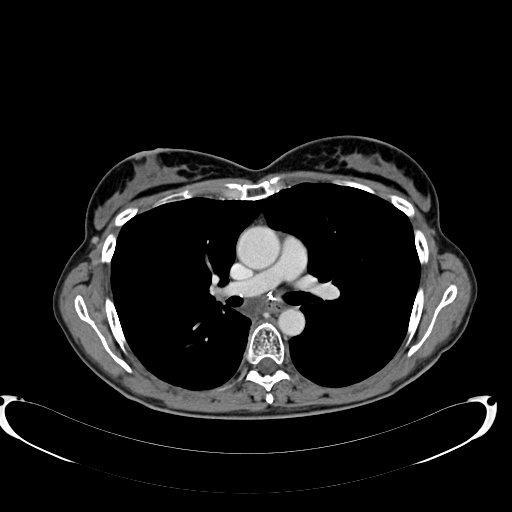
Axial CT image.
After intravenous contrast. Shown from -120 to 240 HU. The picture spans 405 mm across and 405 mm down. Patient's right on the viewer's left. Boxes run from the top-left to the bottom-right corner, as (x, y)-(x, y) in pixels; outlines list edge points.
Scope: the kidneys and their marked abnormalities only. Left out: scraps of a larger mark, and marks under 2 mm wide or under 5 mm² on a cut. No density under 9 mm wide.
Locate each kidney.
The slice lies above the level of the kidney, by roughly 15 cm; no kidney tissue is cut.
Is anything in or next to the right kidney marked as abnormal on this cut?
No.
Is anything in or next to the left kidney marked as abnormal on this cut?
No.